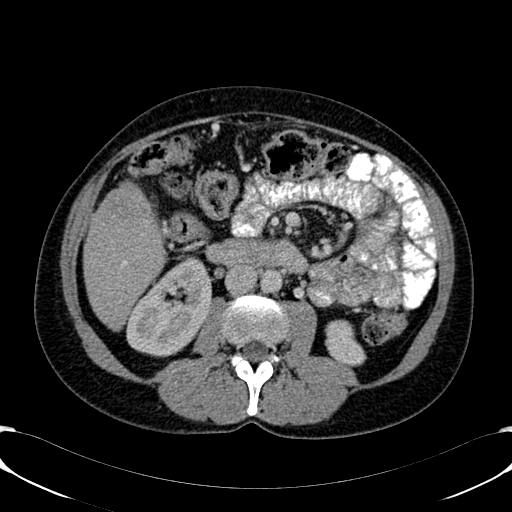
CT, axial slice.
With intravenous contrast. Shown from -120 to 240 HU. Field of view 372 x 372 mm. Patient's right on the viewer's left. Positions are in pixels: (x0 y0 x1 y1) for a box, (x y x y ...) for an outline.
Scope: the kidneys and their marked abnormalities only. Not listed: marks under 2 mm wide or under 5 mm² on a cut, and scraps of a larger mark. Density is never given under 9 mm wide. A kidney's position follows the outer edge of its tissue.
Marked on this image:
The right renal parenchyma is at (124 256 214 359). Left kidney (323 318 368 369), cut through its lower pole.
No focal abnormality is marked in either kidney on this image.